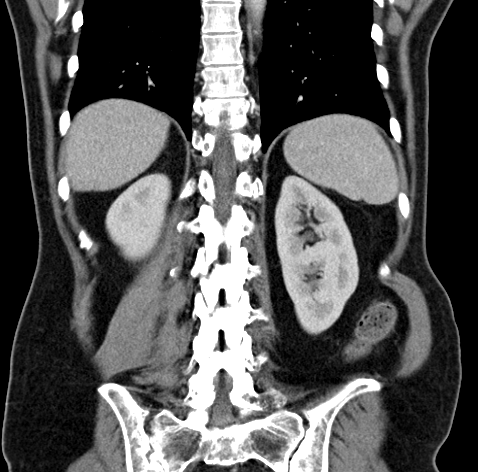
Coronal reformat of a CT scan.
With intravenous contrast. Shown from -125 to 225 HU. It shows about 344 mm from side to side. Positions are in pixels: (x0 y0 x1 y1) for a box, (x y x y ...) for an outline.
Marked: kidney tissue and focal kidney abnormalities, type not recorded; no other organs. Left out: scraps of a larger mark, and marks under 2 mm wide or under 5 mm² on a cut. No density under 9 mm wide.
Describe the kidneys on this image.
The right renal parenchyma is at (103 172 173 262). Left kidney (273 174 361 336).
No focal abnormality is recorded in either kidney on this cut.